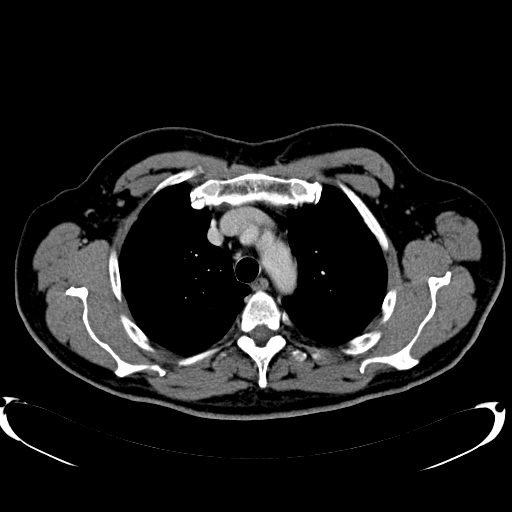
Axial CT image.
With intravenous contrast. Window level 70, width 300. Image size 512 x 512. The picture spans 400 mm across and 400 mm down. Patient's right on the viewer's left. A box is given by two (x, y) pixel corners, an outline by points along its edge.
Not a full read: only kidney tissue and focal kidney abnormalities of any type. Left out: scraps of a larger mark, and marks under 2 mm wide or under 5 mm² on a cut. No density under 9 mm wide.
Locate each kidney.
No kidney is on this slice, which lies about 18 cm above the level of the kidneys.
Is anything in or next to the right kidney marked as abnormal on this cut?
No.
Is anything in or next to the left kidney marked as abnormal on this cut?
No.